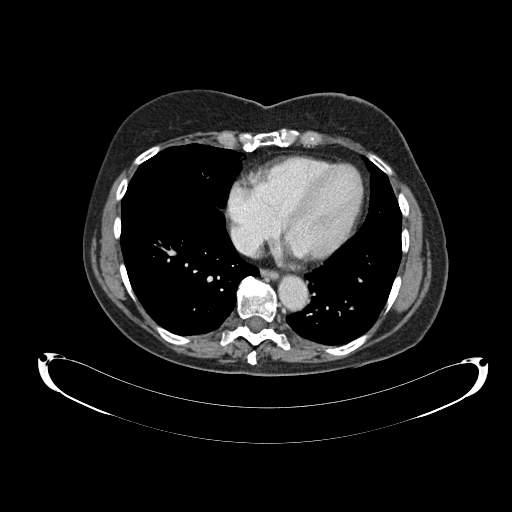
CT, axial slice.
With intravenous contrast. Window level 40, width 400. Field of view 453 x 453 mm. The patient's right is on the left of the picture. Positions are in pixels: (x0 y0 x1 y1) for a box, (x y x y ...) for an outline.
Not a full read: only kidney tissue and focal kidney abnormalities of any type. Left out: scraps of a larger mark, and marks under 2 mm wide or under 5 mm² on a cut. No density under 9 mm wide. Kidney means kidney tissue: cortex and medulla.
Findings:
This slice is roughly 8 cm above the level of the kidneys and shows no kidney.